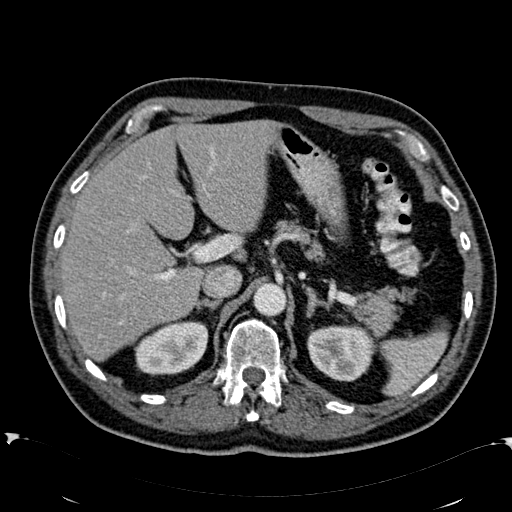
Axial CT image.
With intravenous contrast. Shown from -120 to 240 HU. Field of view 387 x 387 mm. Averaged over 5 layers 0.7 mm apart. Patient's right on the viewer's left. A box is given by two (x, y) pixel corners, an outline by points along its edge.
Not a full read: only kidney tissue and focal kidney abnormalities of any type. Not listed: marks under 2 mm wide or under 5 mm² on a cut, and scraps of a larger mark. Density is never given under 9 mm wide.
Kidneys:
Right kidney tissue: (134, 320)-(210, 376), cut through its upper pole. Left kidney tissue: (306, 325)-(375, 383), cut through its upper pole.
No focal abnormality is marked in either kidney on this image.